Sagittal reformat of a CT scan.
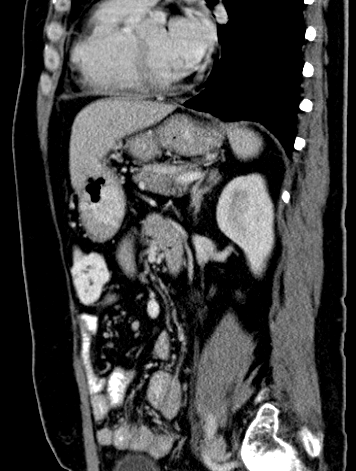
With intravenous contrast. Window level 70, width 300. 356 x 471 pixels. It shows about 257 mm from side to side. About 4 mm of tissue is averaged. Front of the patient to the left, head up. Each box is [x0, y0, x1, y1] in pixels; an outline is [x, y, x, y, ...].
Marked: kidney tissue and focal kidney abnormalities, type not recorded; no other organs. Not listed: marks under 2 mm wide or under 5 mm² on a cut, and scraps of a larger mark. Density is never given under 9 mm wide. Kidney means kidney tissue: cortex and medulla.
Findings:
Left kidney tissue: outline [250, 174, 260, 174, 264, 177, 268, 189, 268, 195, 274, 207, 274, 247, 266, 262, 262, 275, 256, 275, 250, 270, 247, 266, 248, 263, 245, 255, 240, 248, 221, 231, 216, 220, 216, 209, 219, 197, 226, 185, 234, 178].
No focal abnormality is marked in the left kidney on this image.